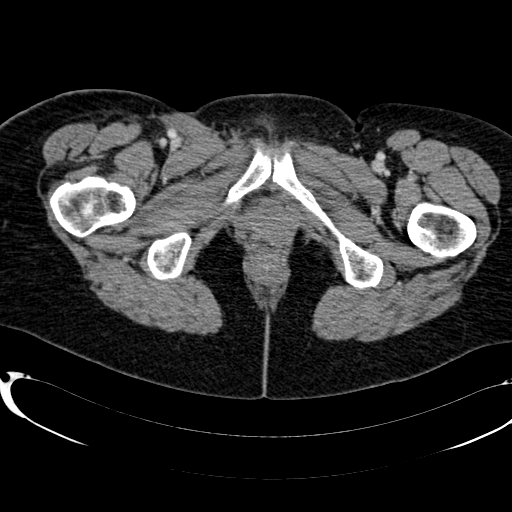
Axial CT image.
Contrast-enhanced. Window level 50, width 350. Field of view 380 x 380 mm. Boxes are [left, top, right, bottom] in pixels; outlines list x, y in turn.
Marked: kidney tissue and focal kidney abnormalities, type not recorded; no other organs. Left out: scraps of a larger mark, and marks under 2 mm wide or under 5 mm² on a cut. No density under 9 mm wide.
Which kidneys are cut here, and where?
No kidney is on this slice, which lies about 18 cm below the level of the kidneys.
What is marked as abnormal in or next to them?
None.